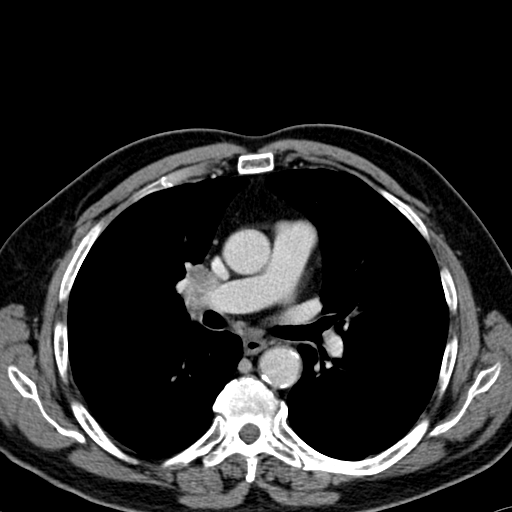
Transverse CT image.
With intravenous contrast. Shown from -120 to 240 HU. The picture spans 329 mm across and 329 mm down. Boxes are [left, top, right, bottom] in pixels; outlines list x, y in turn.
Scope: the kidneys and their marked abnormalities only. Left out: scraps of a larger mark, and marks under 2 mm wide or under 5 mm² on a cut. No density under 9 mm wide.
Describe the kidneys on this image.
This slice is about 12 cm above the level of the kidneys and shows no kidney.